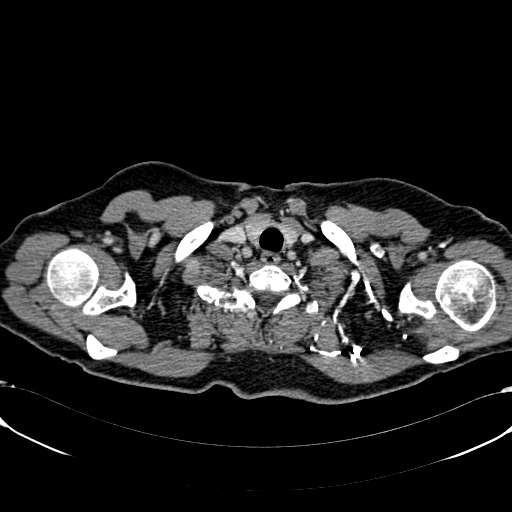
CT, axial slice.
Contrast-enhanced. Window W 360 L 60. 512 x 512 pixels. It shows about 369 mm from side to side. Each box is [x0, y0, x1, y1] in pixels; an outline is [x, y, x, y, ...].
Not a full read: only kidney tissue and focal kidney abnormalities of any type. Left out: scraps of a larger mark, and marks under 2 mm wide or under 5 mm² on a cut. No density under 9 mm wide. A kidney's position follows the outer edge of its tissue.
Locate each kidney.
This slice is roughly 24 cm above the level of the kidneys and shows no kidney.
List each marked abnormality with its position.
None.